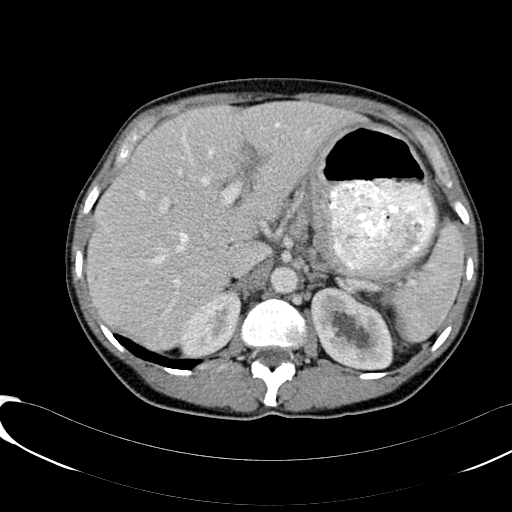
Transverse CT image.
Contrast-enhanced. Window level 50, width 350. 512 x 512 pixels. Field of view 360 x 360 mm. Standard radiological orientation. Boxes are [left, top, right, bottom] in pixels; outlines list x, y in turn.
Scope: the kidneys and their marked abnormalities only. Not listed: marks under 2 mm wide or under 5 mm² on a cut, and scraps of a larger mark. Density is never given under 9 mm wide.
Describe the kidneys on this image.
Right kidney tissue: [180, 291, 242, 359]; the slice crosses its upper third. The left renal parenchyma is at [309, 287, 394, 372].
No lesion is recorded in either kidney on this cut.